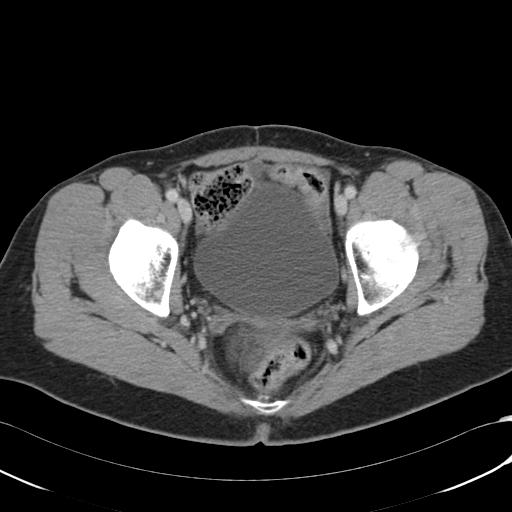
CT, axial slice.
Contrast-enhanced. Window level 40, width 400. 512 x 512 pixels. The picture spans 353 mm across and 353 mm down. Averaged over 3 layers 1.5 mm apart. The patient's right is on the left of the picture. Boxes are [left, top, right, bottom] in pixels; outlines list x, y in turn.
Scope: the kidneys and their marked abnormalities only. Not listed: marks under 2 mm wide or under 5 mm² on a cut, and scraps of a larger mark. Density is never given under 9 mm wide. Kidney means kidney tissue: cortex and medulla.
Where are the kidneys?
No kidney is on this slice, which lies about 15 cm below the level of the kidneys.
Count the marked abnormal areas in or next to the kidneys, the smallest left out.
None.